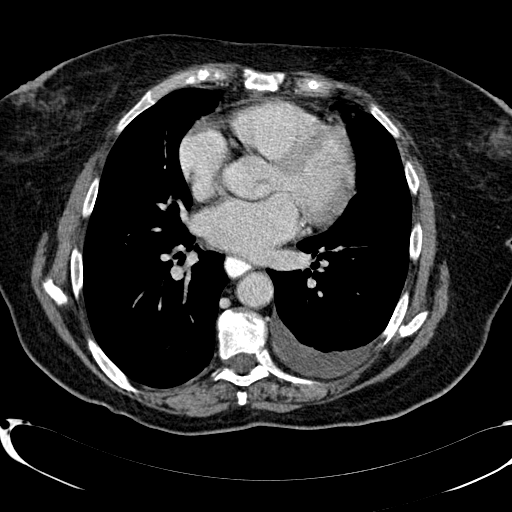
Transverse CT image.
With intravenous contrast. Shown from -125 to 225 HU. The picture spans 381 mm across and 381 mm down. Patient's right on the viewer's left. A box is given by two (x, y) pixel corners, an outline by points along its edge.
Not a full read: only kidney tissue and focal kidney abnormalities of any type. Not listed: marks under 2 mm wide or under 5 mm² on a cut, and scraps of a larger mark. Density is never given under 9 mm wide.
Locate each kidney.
This slice is roughly 10 cm above the level of the kidneys and shows no kidney.
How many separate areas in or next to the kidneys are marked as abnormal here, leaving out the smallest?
None.